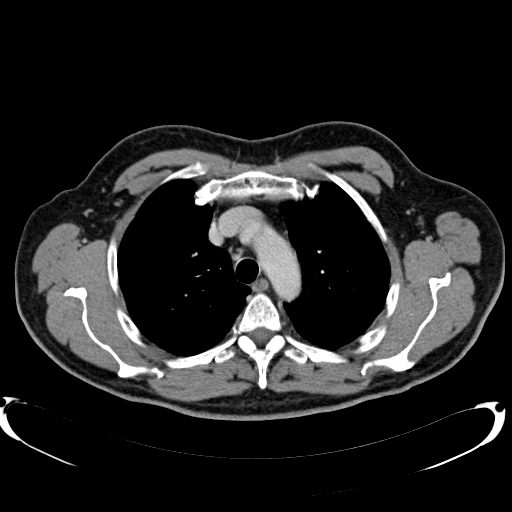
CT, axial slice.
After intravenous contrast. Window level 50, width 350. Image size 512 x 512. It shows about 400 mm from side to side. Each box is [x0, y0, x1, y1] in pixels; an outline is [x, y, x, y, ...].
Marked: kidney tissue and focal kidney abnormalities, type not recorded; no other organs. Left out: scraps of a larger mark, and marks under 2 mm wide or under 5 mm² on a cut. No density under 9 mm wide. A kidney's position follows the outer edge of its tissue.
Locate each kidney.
No kidney is on this slice, which lies about 18 cm above the level of the kidneys.
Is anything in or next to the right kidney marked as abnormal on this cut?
No.
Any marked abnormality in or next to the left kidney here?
No.